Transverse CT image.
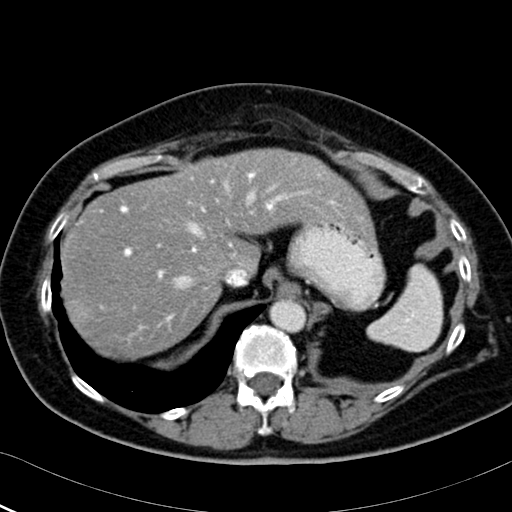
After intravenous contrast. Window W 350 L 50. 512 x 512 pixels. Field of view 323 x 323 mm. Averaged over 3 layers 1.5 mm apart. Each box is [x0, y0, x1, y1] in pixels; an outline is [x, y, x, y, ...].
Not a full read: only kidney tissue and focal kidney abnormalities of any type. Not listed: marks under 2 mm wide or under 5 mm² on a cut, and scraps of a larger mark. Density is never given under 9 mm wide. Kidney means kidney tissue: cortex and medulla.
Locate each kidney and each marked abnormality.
The slice lies above the level of the kidneys, by about 3 cm; no kidney tissue is cut.